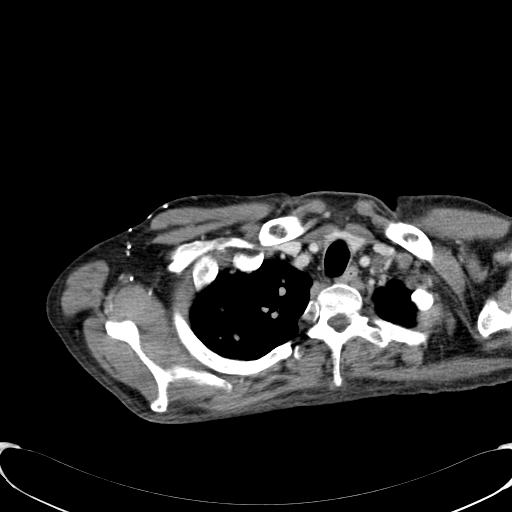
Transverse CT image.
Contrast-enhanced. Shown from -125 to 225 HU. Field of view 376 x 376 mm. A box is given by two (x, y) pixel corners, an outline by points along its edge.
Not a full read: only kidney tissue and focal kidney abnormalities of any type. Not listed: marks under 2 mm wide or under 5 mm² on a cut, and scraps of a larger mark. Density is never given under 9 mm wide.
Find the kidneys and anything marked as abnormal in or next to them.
No kidney is on this slice, which lies about 24 cm above the level of the kidneys.